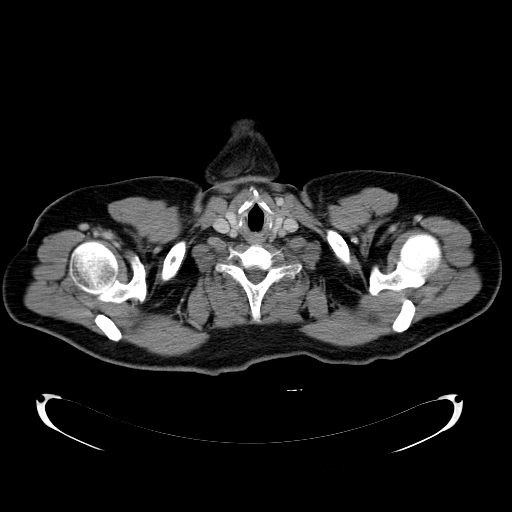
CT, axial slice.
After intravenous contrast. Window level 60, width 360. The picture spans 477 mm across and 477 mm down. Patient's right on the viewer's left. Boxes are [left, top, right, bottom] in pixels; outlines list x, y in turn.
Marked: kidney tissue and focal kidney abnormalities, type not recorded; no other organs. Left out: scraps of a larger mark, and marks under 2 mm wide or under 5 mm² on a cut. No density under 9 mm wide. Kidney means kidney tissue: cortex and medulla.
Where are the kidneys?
No kidney is on this slice, which lies roughly 27 cm above the level of the kidneys.
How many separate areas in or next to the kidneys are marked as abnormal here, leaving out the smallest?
None.